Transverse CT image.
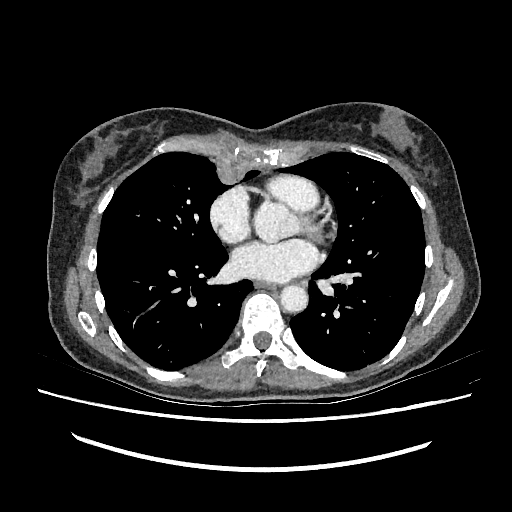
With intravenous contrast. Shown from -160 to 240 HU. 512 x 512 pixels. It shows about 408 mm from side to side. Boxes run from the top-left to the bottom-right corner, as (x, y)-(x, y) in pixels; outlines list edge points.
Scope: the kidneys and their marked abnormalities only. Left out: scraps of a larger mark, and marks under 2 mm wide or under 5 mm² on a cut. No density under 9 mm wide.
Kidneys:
The slice lies above the level of the kidneys, by roughly 10 cm; no kidney tissue is cut.